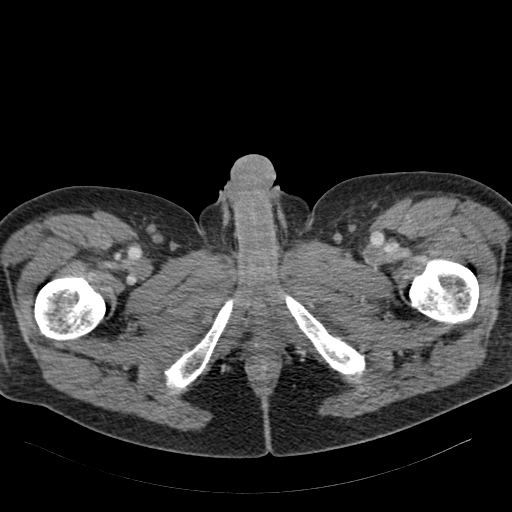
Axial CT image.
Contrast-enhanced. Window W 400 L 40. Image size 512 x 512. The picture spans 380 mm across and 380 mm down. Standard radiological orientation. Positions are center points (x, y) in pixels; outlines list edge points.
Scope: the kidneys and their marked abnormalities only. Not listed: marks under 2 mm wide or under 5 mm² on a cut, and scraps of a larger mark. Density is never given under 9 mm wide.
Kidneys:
The slice lies below the level of the kidneys, by about 23 cm; no kidney tissue is cut.